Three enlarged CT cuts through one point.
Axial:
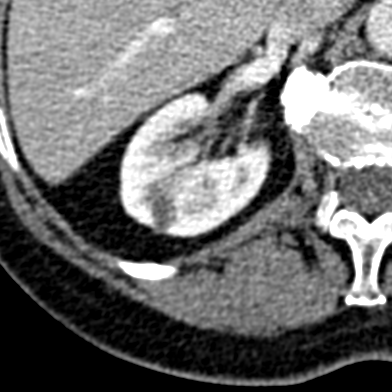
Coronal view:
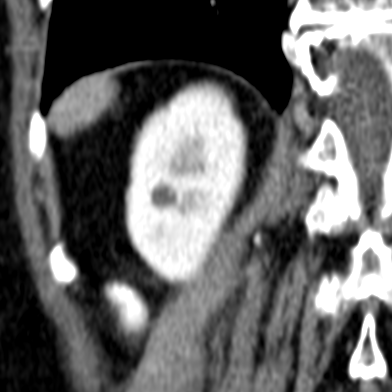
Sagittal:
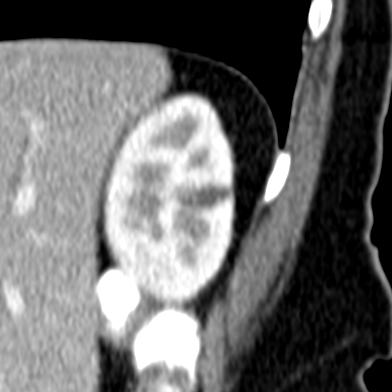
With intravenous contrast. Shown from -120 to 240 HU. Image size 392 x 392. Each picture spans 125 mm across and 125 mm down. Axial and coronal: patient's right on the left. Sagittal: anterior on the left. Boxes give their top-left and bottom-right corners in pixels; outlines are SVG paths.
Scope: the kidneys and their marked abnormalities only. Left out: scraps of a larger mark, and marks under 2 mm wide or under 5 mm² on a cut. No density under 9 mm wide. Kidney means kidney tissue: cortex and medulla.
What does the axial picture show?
Right kidney tissue: outline M193 94L204 97V100L208 103L209 111L201 121H196L194 125L189 128L183 137V145L179 147V150L181 152L194 150V163L196 165H201L204 161H222L223 158H236L251 146H263L264 149L269 152L268 174L260 184V190L254 194V197L248 205L240 208L234 215L227 217L219 227H211L209 231H205L199 235L180 239L169 237L165 233L175 218V209L168 198H159L152 207L154 227H145L143 223L135 221L134 218L125 211V207L119 198V168L129 148V142L134 139L135 133L140 131L142 127L158 113L160 108L166 107L169 102H177L183 100L185 96H191Z, cut through its middle third.
The right kidney has an abnormality of 11 x 8 mm, posterolateral part, outline M158 198H169L175 208V219L173 221V223L165 231H158L156 229V227L154 225V221L152 219V206Z.
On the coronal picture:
Right kidney tissue: x1=123 y1=83 x2=249 y2=284.
8 x 8 mm abnormality of the right kidney, middle third, outline M159 182H164L168 186H171L175 188L174 204L170 206H167L163 209L155 205L152 200L153 189Z.
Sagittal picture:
Right kidney tissue: outline M179 97H200L215 108L223 133L231 150L233 162L232 189L230 190L216 184H208L200 190L198 203L213 207L220 205L226 197L232 194L234 213L231 230V246L215 277L181 307L171 308L143 288L139 282L132 280L124 274L125 269L119 264L117 254L109 242L107 229V191L117 157L132 129L139 124L143 118L151 115L156 109Z.
The right kidney has an abnormality of 11 x 8 mm, posterior middle third, outline M206 183H217L222 186H226L229 189L230 194L223 205L217 206L210 209L205 206H200L197 204L198 191Z.
The abnormality at x1=150 y1=196 x2=177 y2=233 (axial), x1=150 y1=180 x2=177 y2=211 (coronal) and x1=195 y1=181 x2=232 y2=211 (sagittal) is one and the same: right kidney, posterolateral middle third, 7 mm wide, 11 mm deep and 9 mm tall on these cuts.